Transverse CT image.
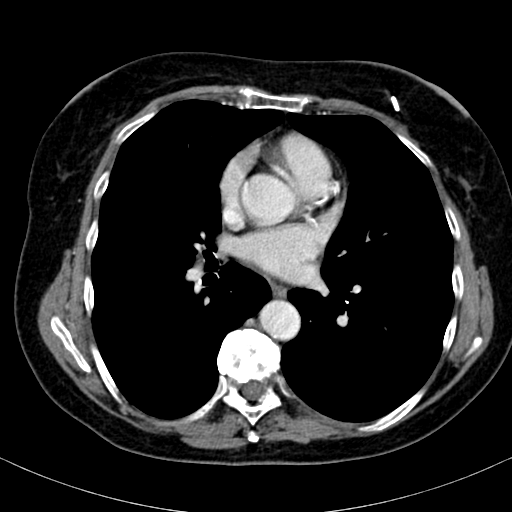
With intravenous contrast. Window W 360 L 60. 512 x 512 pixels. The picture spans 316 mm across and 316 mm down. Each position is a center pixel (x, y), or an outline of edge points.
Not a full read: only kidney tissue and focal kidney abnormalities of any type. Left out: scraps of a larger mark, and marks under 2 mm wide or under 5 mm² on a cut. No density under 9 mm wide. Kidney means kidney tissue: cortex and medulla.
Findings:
No kidney is on this slice, which lies roughly 6 cm above the level of the kidneys.